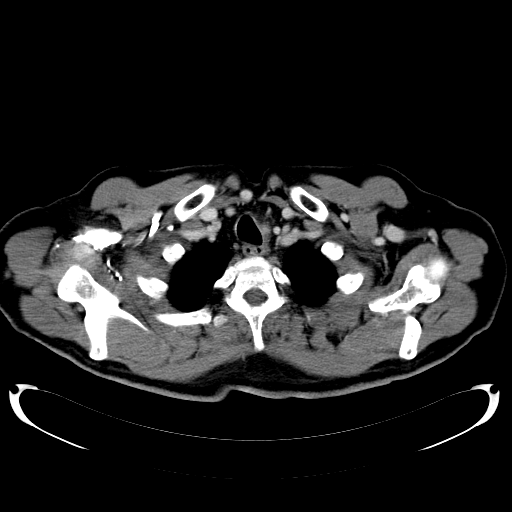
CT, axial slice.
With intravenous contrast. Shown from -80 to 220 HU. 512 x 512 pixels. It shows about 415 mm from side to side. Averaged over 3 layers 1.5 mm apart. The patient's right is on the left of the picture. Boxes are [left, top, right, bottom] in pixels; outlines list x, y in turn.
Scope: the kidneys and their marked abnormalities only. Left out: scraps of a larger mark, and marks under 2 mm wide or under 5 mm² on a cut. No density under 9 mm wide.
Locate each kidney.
This slice is roughly 23 cm above the level of the kidneys and shows no kidney.
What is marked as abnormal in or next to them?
None.